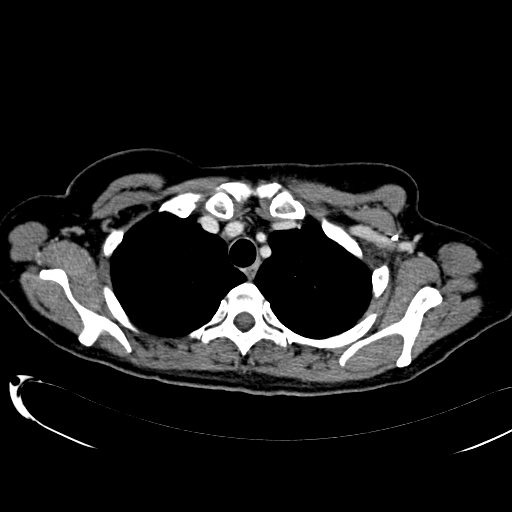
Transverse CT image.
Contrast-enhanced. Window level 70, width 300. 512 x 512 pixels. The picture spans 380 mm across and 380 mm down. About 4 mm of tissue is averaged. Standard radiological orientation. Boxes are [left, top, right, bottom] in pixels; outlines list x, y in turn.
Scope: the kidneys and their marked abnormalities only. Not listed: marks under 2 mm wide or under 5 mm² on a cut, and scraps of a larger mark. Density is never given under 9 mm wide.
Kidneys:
No kidney is on this slice, which lies roughly 21 cm above the level of the kidneys.